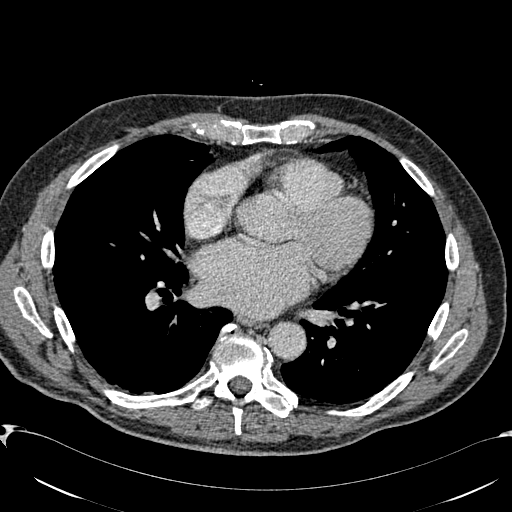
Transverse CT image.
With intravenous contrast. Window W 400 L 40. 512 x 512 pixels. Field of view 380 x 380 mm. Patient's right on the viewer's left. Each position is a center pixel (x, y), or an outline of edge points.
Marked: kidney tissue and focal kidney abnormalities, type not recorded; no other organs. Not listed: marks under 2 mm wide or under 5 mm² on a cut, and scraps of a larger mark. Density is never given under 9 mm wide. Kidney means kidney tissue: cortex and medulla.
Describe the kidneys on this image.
The slice lies above the level of the kidney, by roughly 13 cm; no kidney tissue is cut.